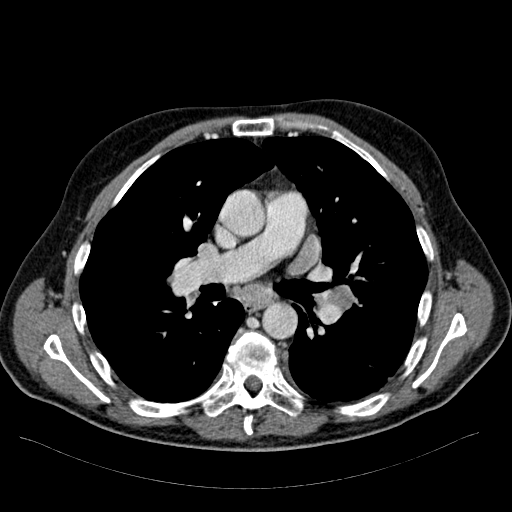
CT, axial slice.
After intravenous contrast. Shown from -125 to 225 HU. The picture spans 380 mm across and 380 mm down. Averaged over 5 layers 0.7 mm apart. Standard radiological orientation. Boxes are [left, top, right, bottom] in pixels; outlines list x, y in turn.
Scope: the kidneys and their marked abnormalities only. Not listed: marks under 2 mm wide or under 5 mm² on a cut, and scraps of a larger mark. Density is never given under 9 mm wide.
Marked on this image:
The slice lies above the level of the kidneys, by roughly 15 cm; no kidney tissue is cut.